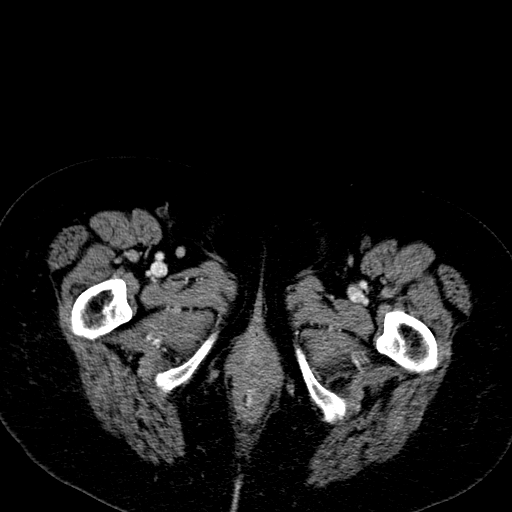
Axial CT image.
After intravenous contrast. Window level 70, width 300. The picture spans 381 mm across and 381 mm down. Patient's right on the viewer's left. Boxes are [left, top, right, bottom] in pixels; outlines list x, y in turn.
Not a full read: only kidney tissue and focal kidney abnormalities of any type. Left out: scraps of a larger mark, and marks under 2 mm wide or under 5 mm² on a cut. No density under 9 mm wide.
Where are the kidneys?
This slice is about 21 cm below the level of the kidneys and shows no kidney.
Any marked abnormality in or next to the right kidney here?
No.
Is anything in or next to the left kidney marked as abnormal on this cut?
No.